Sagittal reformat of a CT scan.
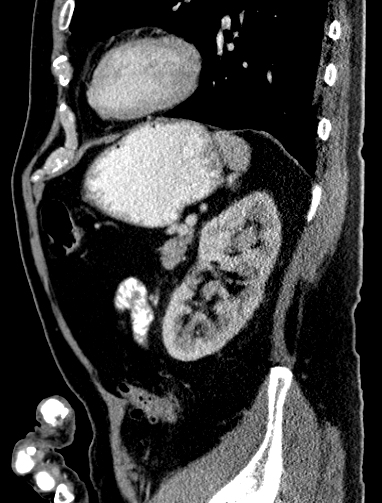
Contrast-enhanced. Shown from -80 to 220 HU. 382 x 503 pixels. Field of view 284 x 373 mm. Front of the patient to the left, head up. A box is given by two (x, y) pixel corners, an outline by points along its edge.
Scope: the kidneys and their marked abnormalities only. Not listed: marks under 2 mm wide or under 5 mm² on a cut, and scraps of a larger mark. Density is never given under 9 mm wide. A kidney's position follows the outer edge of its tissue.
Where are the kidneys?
Left kidney (160, 190)-(283, 364).
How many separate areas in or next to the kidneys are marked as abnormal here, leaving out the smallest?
None.
The left kidney shows no marked focal abnormality here.